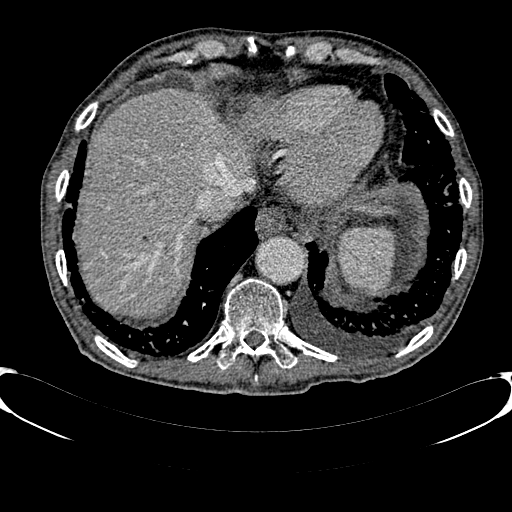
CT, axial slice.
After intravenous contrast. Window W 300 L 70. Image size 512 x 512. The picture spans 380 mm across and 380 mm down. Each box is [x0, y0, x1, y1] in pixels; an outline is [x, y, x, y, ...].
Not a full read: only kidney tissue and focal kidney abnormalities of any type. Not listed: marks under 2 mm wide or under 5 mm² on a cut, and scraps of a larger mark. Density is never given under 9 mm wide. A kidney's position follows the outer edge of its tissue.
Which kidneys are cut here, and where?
The slice lies above the level of the kidneys, by about 3 cm; no kidney tissue is cut.
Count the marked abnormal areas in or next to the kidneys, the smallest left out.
None.